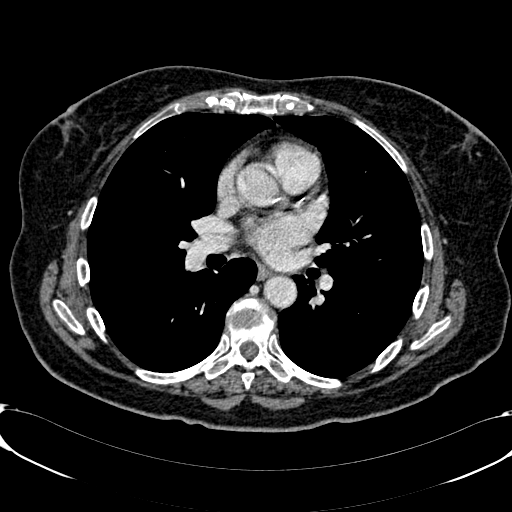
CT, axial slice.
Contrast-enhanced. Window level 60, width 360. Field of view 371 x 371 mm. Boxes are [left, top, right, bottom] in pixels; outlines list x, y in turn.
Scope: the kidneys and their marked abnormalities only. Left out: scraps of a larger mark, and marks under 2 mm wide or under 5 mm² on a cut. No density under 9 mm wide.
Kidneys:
The slice lies above the level of the kidneys, by roughly 11 cm; no kidney tissue is cut.